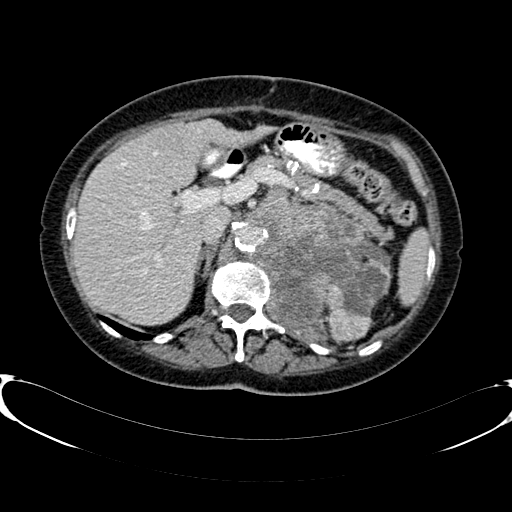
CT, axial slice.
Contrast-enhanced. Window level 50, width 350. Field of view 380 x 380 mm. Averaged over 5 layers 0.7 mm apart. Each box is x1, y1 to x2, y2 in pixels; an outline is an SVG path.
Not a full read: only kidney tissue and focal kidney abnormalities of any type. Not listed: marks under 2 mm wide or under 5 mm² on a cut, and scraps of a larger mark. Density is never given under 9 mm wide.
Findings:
No kidney is on this slice, which lies less than 3 cm above the level of the kidney.